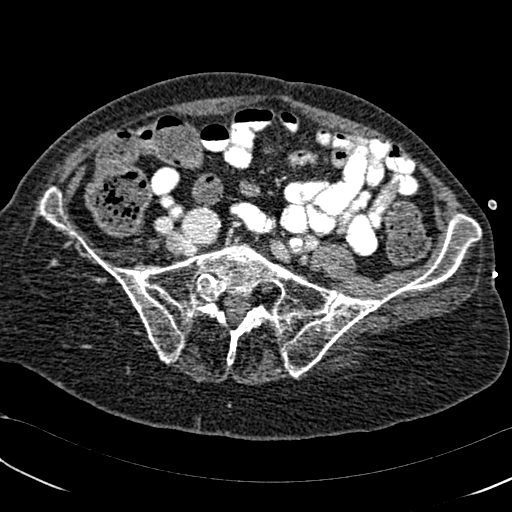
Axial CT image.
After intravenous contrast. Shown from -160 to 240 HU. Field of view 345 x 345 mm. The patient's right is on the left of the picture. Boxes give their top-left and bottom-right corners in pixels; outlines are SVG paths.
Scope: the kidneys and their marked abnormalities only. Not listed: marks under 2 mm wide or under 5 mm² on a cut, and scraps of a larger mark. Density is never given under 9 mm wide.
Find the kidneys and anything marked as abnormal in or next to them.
No kidney is on this slice, which lies about 8 cm below the level of the kidney.